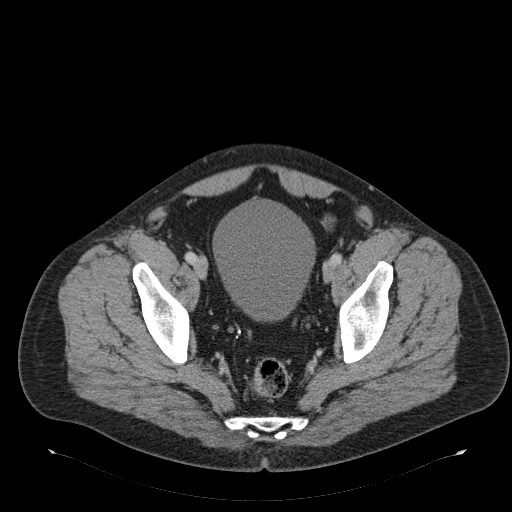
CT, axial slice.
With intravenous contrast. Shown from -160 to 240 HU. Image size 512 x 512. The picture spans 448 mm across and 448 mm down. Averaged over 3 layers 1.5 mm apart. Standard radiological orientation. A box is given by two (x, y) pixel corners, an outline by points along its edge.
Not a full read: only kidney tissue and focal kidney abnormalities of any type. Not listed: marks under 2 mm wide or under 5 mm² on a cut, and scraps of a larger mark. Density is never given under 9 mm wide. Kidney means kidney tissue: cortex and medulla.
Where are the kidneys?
This slice is roughly 17 cm below the level of the kidneys and shows no kidney.
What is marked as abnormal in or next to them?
None.